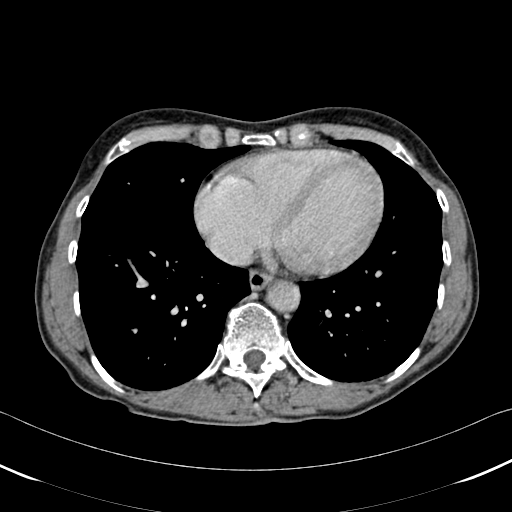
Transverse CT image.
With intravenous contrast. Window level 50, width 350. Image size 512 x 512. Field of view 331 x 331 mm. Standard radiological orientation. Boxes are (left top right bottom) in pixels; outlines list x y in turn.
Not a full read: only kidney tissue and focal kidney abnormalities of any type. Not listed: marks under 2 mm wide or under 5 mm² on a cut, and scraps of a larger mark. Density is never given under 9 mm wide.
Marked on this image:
The slice lies above the level of the kidneys, by roughly 8 cm; no kidney tissue is cut.